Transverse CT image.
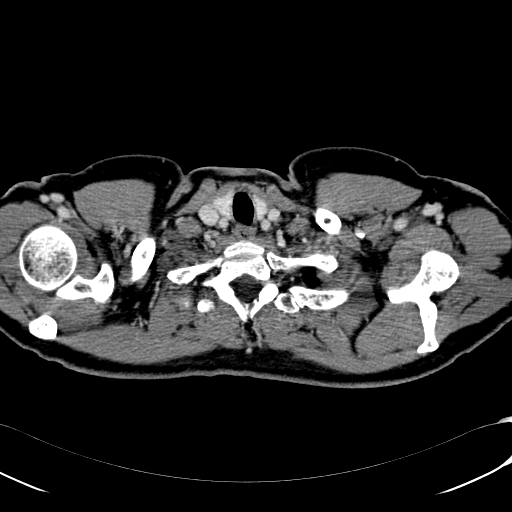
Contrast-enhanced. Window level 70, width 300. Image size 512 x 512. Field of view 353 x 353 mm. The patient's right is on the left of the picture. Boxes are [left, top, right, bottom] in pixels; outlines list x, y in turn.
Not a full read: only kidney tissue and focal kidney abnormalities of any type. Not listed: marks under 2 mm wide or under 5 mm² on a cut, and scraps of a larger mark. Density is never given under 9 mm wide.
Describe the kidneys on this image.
No kidney is on this slice, which lies roughly 26 cm above the level of the kidneys.